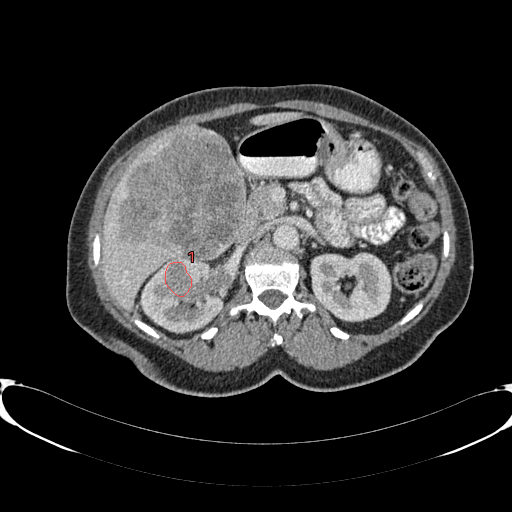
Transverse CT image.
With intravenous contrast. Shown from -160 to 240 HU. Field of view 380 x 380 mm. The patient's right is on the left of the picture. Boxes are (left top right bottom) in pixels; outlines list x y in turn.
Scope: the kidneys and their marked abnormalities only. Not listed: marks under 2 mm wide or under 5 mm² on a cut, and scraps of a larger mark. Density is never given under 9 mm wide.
Right kidney tissue: outline (182 260 202 261 212 265 218 271 226 272 229 275 230 285 221 303 222 306 220 310 210 322 203 325 205 327 200 327 190 332 175 333 168 331 166 328 154 322 142 308 140 299 142 292 148 282 161 268 172 261); the slice crosses its mid portion. Left kidney tissue: outline (358 253 369 253 370 255 376 256 378 259 383 261 388 269 389 275 391 276 391 298 389 299 388 305 383 313 378 315 377 317 369 319 368 321 350 322 335 317 315 298 313 285 311 284 310 267 311 261 317 256 325 254 338 254 349 260 356 256).
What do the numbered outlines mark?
1. Focal abnormality of the right kidney, anterior part, 24 by 17 mm, attenuation near 65 HU, lower than the kidney tissue beside it (about 105 HU).